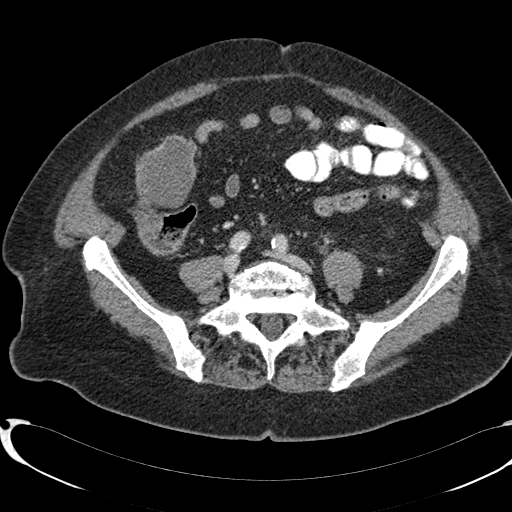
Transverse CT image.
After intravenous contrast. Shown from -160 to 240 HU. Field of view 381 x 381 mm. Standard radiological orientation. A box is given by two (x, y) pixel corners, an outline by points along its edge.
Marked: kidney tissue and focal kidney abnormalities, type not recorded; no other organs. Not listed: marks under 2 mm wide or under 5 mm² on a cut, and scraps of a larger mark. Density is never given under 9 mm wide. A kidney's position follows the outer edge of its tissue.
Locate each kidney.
The slice lies below the level of the kidneys, by roughly 3 cm; no kidney tissue is cut.
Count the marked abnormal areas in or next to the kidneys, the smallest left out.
None.